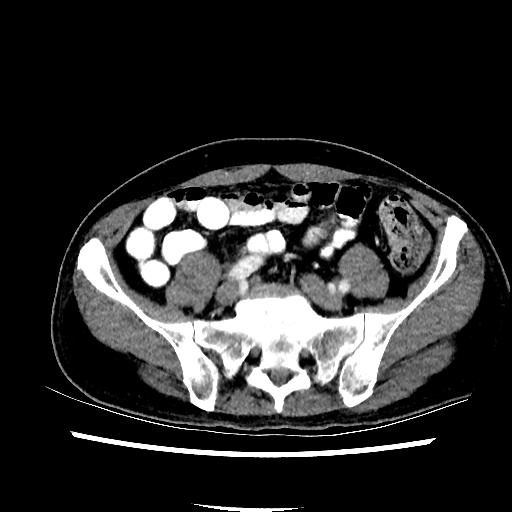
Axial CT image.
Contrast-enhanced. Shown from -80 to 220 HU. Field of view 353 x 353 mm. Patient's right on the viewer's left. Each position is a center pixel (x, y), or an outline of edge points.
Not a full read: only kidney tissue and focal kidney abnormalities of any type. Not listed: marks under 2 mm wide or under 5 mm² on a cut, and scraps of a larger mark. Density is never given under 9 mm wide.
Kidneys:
No kidney is on this slice, which lies roughly 9 cm below the level of the kidneys.